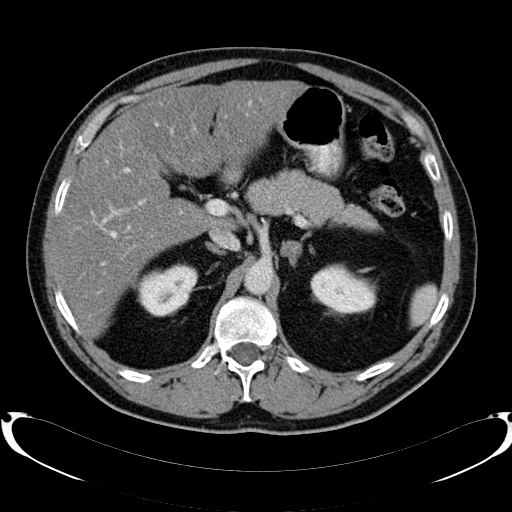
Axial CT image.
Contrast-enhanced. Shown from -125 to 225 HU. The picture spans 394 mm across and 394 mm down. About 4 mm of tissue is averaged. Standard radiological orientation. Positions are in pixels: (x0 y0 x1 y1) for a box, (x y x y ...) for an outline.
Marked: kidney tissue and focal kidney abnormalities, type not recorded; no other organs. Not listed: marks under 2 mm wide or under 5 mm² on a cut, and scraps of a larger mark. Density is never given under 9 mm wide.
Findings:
Right kidney tissue: (137 263 200 318), cut through its upper pole. Left kidney (309 265 378 315); the slice crosses its upper pole.
No focal lesion is recorded in either kidney on this cut.